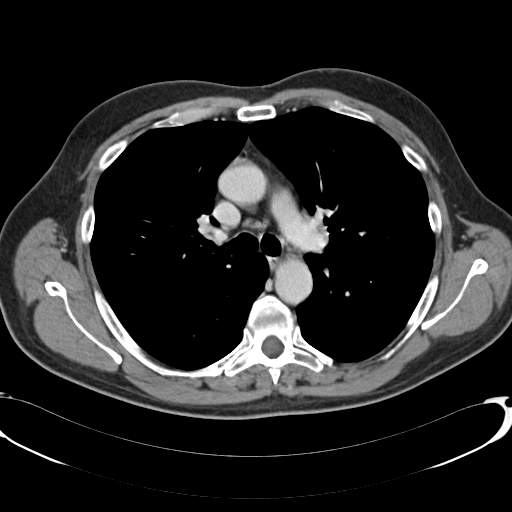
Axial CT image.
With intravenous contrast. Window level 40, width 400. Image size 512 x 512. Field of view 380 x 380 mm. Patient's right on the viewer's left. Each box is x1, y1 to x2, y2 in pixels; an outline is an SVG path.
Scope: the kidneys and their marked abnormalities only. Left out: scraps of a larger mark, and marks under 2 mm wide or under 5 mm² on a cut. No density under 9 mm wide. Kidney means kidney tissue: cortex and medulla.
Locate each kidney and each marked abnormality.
The slice lies above the level of the kidneys, by roughly 15 cm; no kidney tissue is cut.